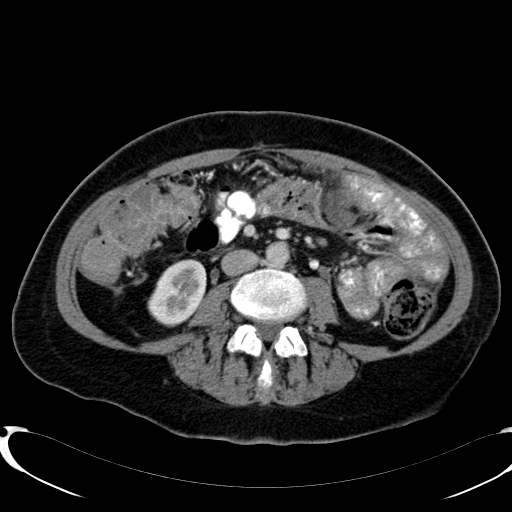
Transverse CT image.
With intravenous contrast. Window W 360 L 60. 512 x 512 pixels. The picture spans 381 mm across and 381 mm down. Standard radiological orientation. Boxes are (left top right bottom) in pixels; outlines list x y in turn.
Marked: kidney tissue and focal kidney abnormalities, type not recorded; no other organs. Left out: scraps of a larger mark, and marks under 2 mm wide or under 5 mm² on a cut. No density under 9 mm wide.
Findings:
The right renal parenchyma is at (147 257 209 327), at the level of its lower third. No left kidney on this image.
No focal abnormality is marked in the right kidney on this image.